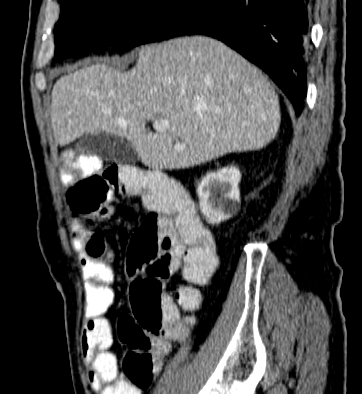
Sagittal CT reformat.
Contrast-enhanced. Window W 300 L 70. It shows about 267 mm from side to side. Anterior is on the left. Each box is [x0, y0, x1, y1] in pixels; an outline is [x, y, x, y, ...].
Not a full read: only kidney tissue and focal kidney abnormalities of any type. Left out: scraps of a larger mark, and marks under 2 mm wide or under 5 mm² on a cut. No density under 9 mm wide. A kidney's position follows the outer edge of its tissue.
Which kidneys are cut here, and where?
Right kidney tissue: outline [223, 167, 237, 167, 239, 200, 230, 199, 221, 205, 223, 214, 229, 219, 213, 226, 204, 217, 200, 200, 197, 197, 197, 188, 202, 184, 204, 180, 203, 177, 206, 173, 219, 173].
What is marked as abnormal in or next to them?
- The right kidney has a focal lesion of 1.5 x 1.3 cm, posterior part, at [220, 198, 242, 218]; about 20 HU inside, lower than the kidney tissue beside it (about 85 HU).